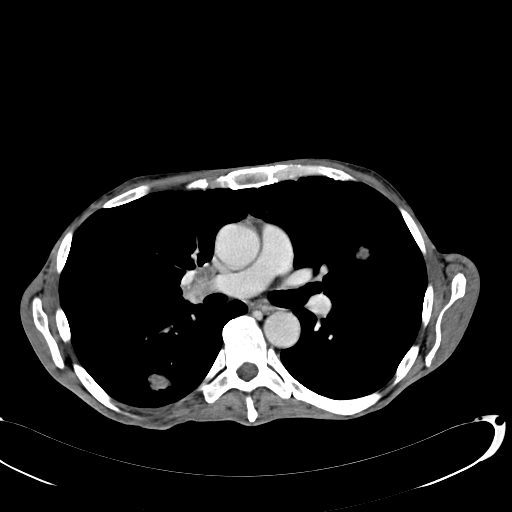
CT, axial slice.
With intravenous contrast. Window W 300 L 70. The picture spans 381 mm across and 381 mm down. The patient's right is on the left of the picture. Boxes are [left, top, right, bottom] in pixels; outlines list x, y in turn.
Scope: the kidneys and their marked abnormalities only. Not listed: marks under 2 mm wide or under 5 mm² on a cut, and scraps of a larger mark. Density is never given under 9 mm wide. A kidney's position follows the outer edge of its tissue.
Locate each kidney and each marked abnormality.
No kidney is on this slice, which lies roughly 20 cm above the level of the kidney.